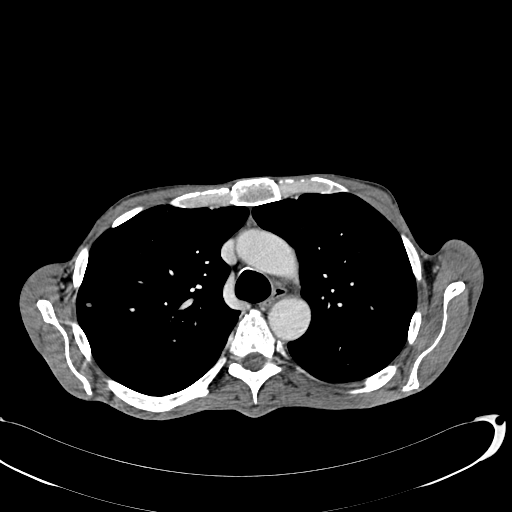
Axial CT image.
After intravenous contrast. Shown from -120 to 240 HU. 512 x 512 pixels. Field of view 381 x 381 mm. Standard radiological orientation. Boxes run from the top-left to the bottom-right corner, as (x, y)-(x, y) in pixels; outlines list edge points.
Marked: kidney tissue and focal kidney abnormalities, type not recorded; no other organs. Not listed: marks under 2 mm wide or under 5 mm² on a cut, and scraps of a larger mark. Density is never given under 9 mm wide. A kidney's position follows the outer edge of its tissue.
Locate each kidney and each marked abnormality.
No kidney is on this slice, which lies about 24 cm above the level of the kidney.